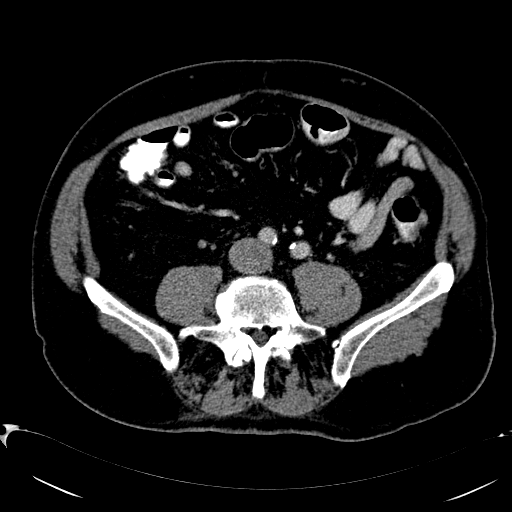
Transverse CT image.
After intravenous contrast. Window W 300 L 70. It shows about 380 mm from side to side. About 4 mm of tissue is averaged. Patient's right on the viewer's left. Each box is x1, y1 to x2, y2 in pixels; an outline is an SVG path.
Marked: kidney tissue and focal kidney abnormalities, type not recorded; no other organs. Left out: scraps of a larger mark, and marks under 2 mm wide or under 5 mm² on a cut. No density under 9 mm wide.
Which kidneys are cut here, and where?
No kidney is on this slice, which lies about 5 cm below the level of the kidney.
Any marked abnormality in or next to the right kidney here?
No.
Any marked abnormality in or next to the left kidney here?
No.